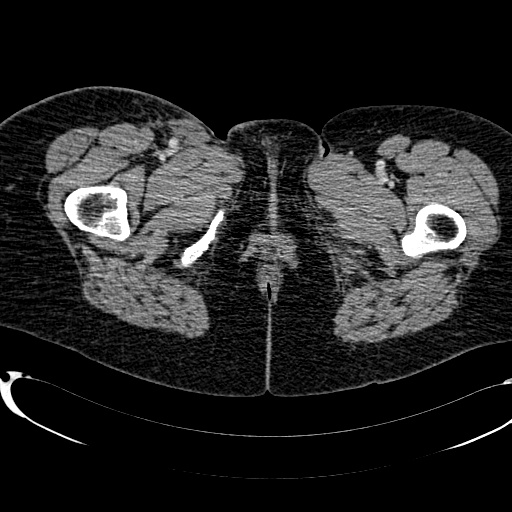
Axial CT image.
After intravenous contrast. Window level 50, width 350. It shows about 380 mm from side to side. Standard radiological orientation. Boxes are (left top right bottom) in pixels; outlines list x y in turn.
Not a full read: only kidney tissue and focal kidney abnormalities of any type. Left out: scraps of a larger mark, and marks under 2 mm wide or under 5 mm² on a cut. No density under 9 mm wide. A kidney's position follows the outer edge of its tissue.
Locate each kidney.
The slice lies below the level of the kidneys, by roughly 20 cm; no kidney tissue is cut.
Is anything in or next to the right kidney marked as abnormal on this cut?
No.
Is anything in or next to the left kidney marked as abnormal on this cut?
No.